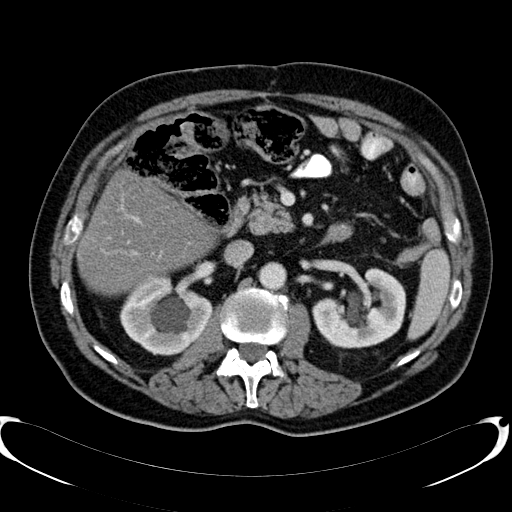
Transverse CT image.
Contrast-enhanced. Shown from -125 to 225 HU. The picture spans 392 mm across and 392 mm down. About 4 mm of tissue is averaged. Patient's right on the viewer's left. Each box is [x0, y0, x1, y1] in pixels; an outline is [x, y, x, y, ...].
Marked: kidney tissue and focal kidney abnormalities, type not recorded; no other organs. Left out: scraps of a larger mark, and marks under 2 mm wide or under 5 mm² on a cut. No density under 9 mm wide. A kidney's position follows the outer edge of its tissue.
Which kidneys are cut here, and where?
Right kidney [118, 274, 214, 357]. Left kidney tissue: [311, 266, 408, 349]; the slice crosses its mid portion.
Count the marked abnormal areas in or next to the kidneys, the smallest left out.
None.
No focal abnormality is marked in either kidney on this image.